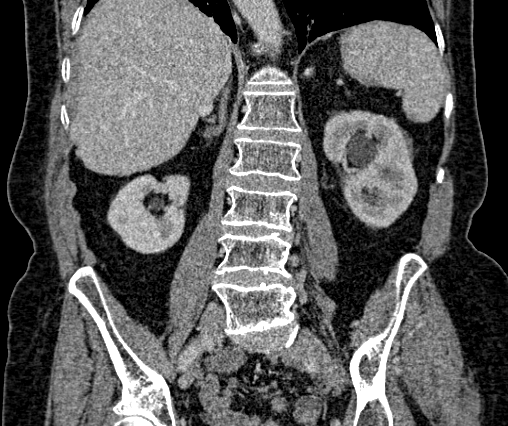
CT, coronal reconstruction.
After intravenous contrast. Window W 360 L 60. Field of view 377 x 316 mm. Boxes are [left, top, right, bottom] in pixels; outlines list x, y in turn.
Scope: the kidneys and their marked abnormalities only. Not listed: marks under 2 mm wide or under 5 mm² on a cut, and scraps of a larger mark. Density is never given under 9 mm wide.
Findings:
Right kidney [106, 172, 193, 256]. Left kidney tissue: [322, 110, 420, 229].
No focal lesion is recorded in either kidney on this cut.